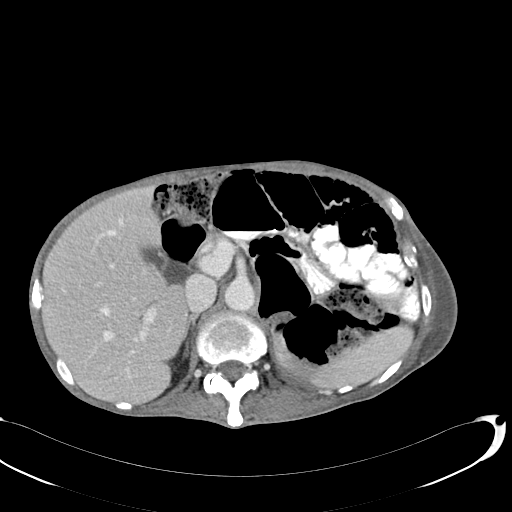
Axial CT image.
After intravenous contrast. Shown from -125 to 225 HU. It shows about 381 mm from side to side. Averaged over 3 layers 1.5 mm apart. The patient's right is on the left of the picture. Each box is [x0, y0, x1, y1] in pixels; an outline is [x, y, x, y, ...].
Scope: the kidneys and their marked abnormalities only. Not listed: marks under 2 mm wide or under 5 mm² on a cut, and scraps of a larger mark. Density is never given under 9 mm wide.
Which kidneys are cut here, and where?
This slice is less than 3 cm above the level of the kidney and shows no kidney.
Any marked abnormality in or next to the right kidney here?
No.
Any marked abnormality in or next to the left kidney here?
No.